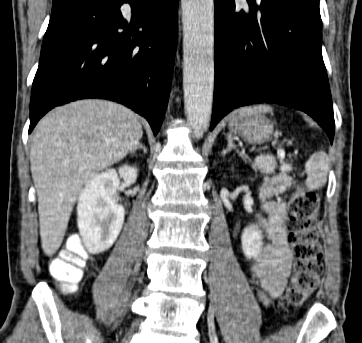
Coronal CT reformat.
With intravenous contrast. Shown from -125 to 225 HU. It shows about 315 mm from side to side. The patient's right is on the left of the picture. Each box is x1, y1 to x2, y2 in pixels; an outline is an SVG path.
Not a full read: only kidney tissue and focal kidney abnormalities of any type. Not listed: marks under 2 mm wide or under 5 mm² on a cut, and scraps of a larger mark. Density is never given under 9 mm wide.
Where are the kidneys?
Right kidney x1=75 y1=163 x2=139 y2=257. Left kidney tissue: x1=239 y1=225 x2=265 y2=262.
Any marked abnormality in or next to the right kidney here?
No. No focal abnormality is marked in the right kidney on this image.
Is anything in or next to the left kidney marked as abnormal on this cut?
None to list on this cut.